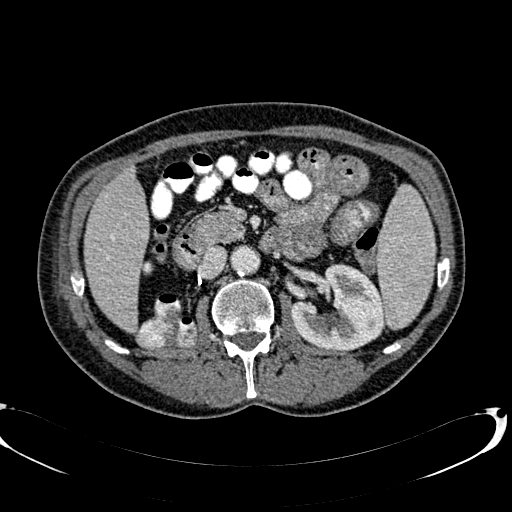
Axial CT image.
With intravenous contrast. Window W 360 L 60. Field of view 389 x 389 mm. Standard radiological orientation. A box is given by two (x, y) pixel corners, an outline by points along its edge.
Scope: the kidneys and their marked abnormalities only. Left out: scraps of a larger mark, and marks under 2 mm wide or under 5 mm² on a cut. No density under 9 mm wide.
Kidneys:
The right renal fossa holds no kidney. Left kidney tissue: (290, 263)-(385, 353); the slice crosses its middle third.
No focal abnormality is marked in the left kidney on this image.